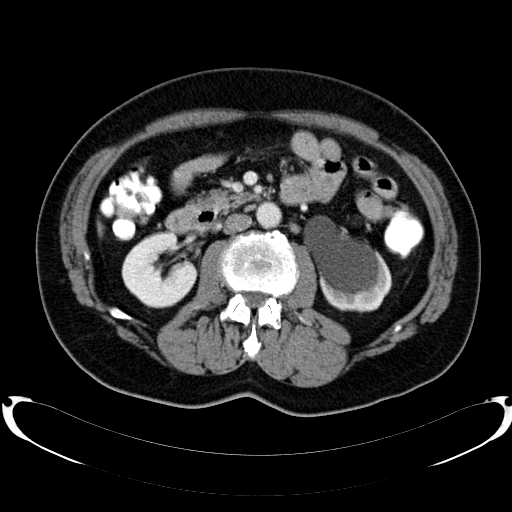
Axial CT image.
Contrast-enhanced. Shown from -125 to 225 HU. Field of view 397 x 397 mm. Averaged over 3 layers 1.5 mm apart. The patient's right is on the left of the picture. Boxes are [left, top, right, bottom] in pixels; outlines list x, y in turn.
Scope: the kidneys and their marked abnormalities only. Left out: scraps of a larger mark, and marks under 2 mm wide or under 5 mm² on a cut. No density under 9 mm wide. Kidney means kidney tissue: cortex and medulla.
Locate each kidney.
Right kidney tissue: [120, 231, 198, 310]; the slice crosses its interpolar region. Left kidney [318, 250, 393, 313].
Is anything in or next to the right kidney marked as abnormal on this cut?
No. No focal abnormality is marked in the right kidney on this image.
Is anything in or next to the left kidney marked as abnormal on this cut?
No. No focal abnormality is recorded in the left kidney on this cut.